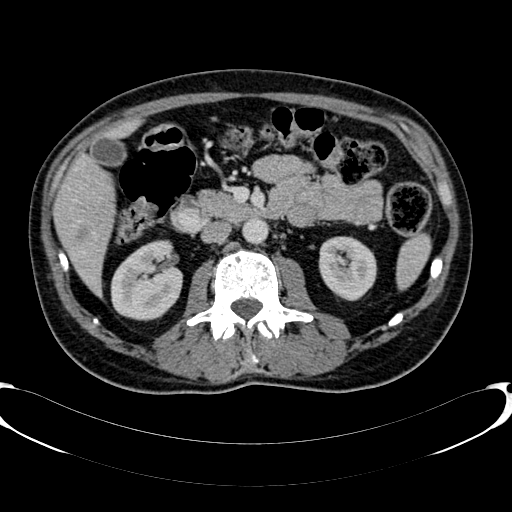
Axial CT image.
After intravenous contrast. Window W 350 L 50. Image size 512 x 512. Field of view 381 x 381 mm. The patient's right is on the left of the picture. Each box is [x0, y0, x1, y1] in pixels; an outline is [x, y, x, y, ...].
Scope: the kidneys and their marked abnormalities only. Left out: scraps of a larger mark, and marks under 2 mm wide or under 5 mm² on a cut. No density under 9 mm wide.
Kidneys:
Right kidney tissue: [109, 240, 184, 322]; the slice crosses its middle third. Left kidney [316, 235, 379, 303].
No focal abnormality is marked in either kidney on this image.